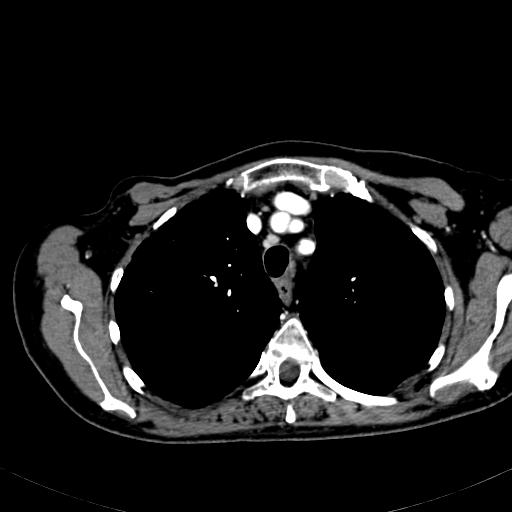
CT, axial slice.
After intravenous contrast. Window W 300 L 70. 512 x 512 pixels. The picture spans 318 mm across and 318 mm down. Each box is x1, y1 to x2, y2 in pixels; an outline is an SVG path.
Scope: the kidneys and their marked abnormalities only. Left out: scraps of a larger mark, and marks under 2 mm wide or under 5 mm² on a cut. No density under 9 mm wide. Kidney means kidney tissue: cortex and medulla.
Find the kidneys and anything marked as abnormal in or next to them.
No kidney is on this slice, which lies about 19 cm above the level of the kidneys.